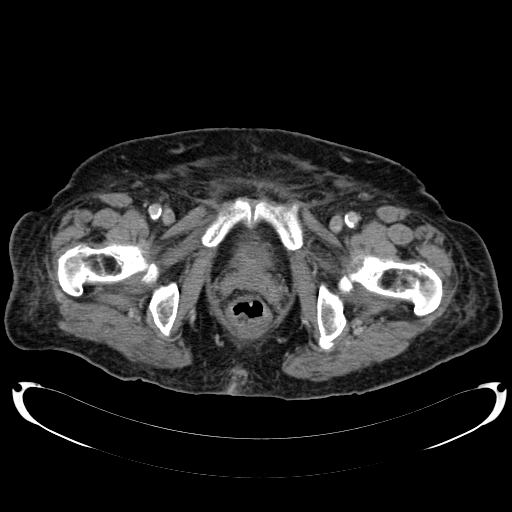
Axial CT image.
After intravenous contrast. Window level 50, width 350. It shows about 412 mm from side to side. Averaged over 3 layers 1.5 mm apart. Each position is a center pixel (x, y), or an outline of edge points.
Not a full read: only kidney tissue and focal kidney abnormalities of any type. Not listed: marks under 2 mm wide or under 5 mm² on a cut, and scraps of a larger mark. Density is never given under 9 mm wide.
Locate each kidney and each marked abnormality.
The slice lies below the level of the kidneys, by roughly 18 cm; no kidney tissue is cut.